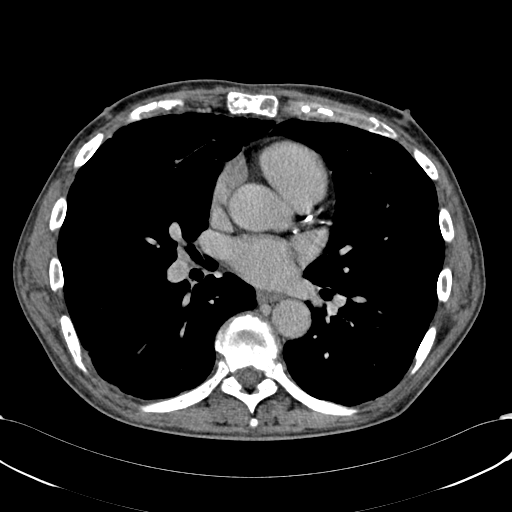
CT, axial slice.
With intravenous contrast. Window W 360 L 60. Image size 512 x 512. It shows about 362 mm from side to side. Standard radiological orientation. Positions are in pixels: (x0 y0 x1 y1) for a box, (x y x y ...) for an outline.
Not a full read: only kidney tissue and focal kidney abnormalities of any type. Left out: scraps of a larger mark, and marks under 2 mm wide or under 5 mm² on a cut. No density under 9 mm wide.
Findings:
The slice lies above the level of the kidneys, by about 12 cm; no kidney tissue is cut.